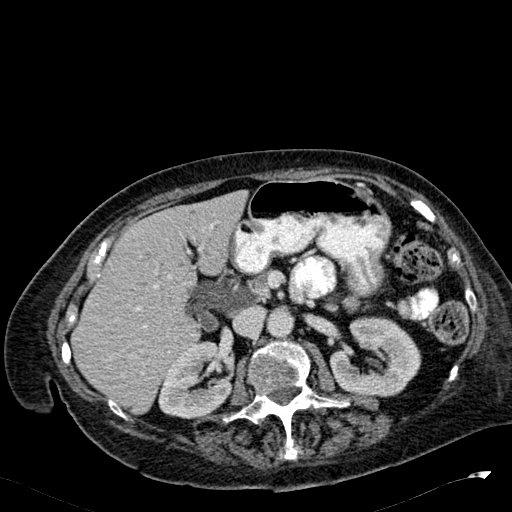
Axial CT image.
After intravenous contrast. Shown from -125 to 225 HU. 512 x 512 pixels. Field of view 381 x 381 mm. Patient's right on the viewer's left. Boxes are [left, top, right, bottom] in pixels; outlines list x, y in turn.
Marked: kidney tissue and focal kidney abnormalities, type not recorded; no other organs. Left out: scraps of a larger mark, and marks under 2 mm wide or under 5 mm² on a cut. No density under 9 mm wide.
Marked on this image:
Right kidney [157, 340, 233, 421], cut through its middle third. The left renal parenchyma is at [328, 317, 422, 397].
No focal abnormality is recorded in either kidney on this cut.